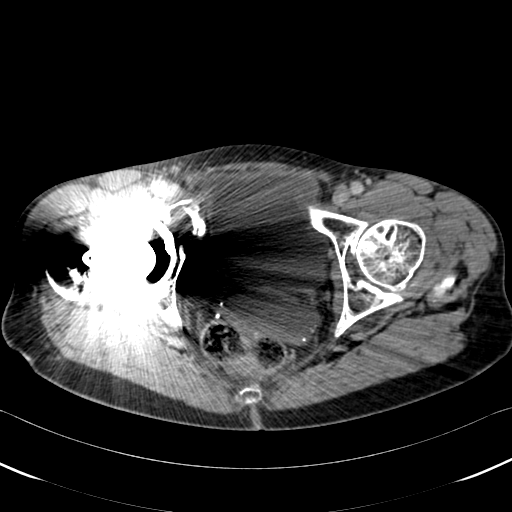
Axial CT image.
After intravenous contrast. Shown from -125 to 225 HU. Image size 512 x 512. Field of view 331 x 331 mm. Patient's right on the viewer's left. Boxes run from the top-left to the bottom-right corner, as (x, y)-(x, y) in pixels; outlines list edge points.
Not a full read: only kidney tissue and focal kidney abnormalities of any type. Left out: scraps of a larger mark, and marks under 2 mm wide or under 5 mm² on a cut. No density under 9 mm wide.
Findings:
This slice is roughly 11 cm below the level of the kidneys and shows no kidney.